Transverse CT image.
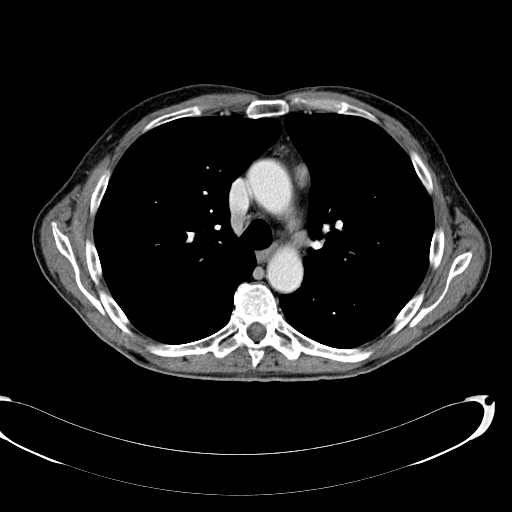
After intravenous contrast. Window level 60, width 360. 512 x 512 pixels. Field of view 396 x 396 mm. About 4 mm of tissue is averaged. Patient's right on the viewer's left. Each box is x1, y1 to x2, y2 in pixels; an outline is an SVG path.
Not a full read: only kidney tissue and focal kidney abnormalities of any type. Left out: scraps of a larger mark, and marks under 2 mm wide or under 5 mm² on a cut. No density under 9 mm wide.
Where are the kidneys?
The slice lies above the level of the kidney, by about 16 cm; no kidney tissue is cut.
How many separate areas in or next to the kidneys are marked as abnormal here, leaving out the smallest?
None.